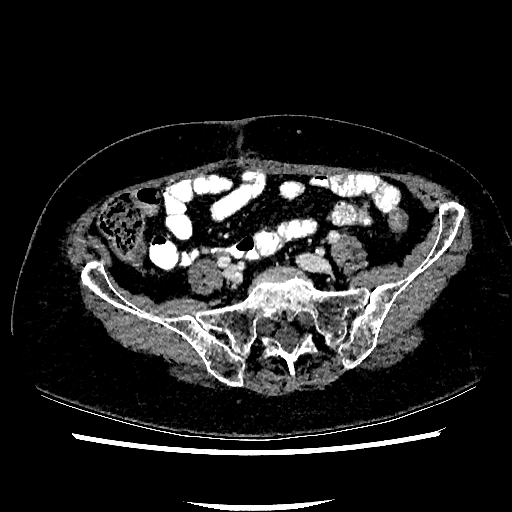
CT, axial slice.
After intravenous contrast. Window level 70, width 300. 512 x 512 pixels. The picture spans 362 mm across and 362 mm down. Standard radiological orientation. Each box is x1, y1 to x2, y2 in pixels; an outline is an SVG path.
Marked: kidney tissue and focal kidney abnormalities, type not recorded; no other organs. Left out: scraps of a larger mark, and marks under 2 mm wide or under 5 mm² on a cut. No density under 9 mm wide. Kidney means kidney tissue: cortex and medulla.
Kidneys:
This slice is about 6 cm below the level of the kidneys and shows no kidney.